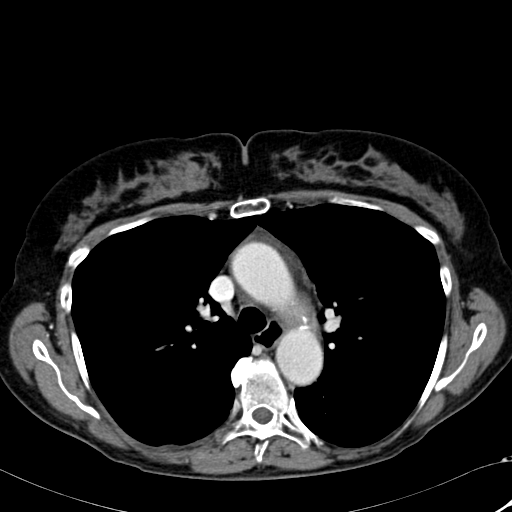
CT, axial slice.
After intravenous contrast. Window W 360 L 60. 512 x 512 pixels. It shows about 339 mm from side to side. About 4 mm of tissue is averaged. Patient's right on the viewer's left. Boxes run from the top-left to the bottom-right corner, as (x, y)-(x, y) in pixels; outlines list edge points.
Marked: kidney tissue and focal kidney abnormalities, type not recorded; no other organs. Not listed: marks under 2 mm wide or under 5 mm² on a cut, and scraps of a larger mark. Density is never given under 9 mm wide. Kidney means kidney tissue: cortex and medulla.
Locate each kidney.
This slice is about 17 cm above the level of the kidney and shows no kidney.
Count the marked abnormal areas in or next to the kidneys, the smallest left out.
None.